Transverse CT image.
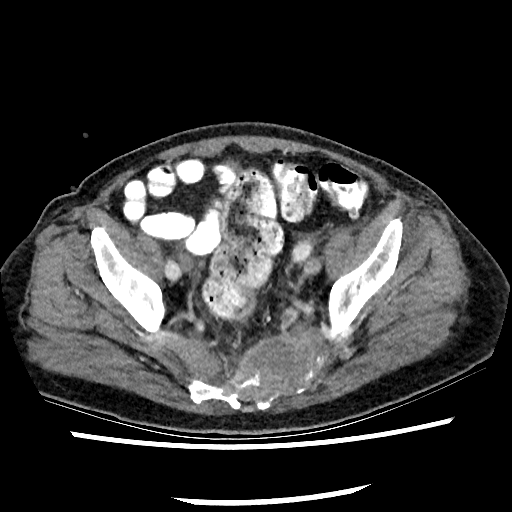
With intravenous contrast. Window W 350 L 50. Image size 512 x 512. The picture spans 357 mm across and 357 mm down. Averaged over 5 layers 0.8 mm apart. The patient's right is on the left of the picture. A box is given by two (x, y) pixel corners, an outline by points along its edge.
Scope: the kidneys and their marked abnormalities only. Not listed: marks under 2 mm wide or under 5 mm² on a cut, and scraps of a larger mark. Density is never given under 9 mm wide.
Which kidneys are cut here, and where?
No kidney is on this slice, which lies roughly 6 cm below the level of the kidneys.
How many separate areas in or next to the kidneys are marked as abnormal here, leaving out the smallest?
None.